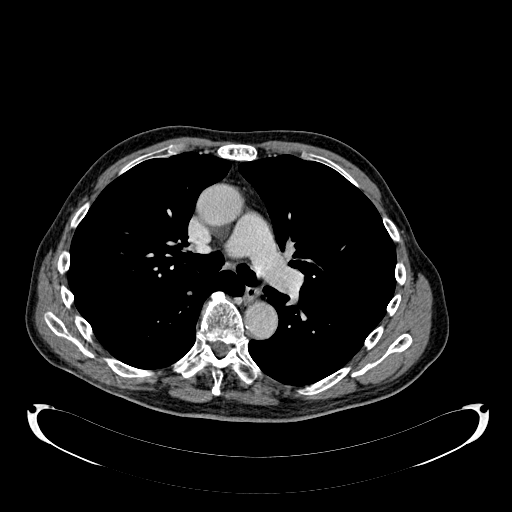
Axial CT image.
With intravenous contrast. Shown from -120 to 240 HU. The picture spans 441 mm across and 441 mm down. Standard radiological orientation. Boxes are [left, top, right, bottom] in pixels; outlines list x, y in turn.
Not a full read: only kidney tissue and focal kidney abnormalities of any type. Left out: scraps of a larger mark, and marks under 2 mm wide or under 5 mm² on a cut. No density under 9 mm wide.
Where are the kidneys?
No kidney is on this slice, which lies roughly 15 cm above the level of the kidneys.
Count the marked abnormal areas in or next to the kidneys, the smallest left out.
None.